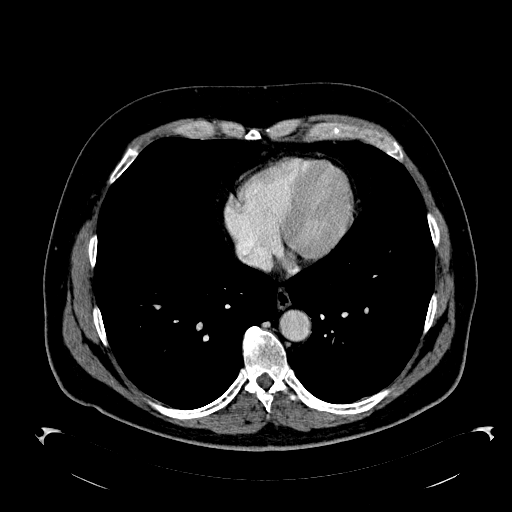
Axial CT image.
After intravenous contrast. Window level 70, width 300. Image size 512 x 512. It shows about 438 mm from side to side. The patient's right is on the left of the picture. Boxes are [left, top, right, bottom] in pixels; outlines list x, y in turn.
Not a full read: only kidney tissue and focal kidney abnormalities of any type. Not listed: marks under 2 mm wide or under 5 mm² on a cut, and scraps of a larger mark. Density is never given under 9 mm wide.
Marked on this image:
No kidney is on this slice, which lies roughly 9 cm above the level of the kidneys.